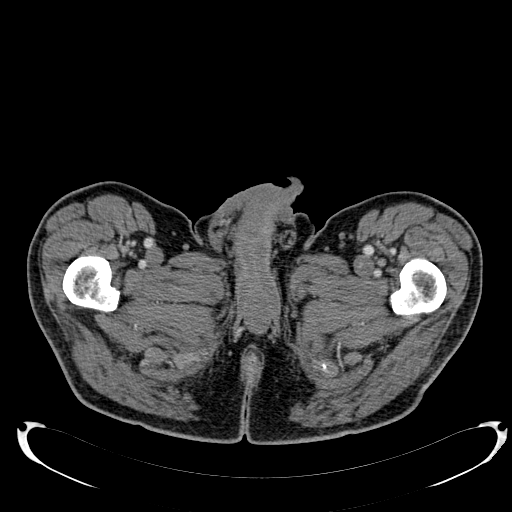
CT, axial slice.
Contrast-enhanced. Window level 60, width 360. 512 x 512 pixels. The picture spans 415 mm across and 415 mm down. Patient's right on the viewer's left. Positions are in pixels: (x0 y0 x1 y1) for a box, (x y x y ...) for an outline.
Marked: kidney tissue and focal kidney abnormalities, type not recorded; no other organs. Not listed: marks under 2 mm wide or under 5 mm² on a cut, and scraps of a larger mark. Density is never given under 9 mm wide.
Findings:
This slice is about 24 cm below the level of the kidneys and shows no kidney.